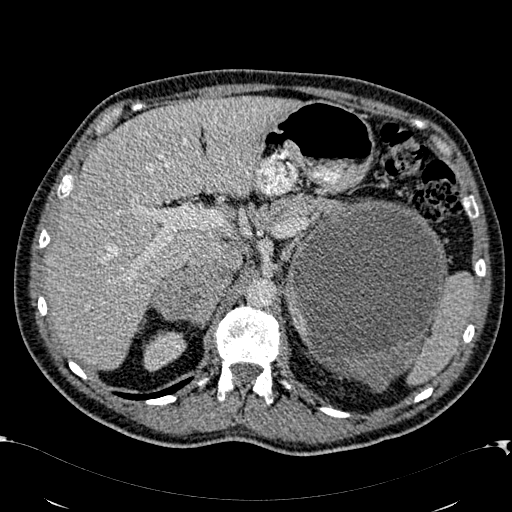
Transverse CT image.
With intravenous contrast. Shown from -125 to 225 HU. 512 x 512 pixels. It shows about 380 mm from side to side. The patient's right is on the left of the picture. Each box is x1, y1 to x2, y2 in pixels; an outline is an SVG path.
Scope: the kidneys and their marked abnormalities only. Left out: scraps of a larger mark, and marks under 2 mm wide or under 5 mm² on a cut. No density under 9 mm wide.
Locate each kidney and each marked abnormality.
Right kidney tissue: outline M165 333H173L180 335L183 339L184 348L182 352L174 360L167 363L158 370L150 371L146 368L144 362L147 345L158 336Z, cut through its upper pole. Left kidney tissue: in two parts, outline M288 299L291 300L293 304L299 310L305 321V333L307 340L304 339L302 334L295 325L292 319L288 305Z and outline M422 333L423 336L406 366L391 378L379 381L388 383V386H384L383 388H372L374 386V384L353 378L336 371L315 356L318 355L321 357H328L344 354L364 353L369 351L390 348L403 345Z.
[{"finding": "abnormality", "kidney": "left", "size": "128 x 112 mm", "density": "attenuation near 15 HU, hypodense to the adjacent parenchyma (40 HU)", "location": "outline M359 204L396 205L423 220L435 232L442 246L444 259L443 279L439 298L435 311L426 330L408 343L400 346L365 353L320 357L312 352L305 334V322L299 311L289 299L288 288L294 263L298 250L303 241L323 222L338 212Z"}]
No focal abnormality is marked in the right kidney on this image.